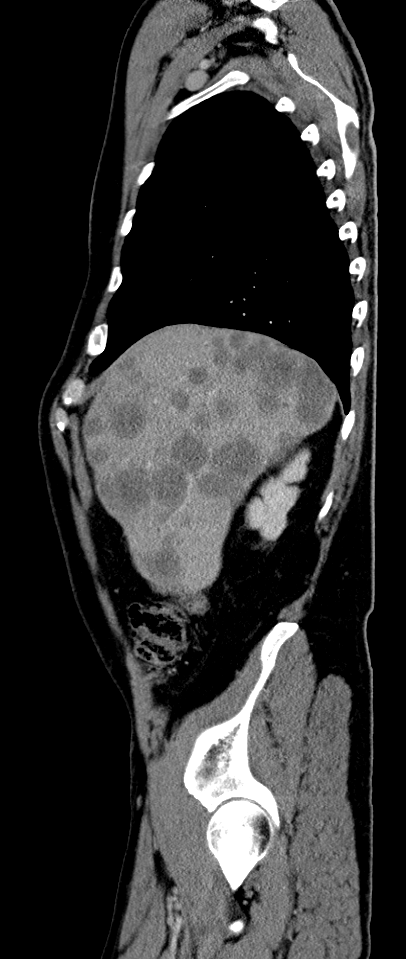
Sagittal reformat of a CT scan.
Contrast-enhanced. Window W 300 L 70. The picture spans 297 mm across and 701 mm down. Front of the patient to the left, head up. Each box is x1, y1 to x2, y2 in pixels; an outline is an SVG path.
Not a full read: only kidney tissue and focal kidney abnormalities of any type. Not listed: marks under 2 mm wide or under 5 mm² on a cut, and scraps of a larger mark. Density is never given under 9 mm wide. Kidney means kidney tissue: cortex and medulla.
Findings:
The right renal parenchyma is at x1=245 y1=449 x2=311 y2=542.
No lesion is recorded in the right kidney on this cut.